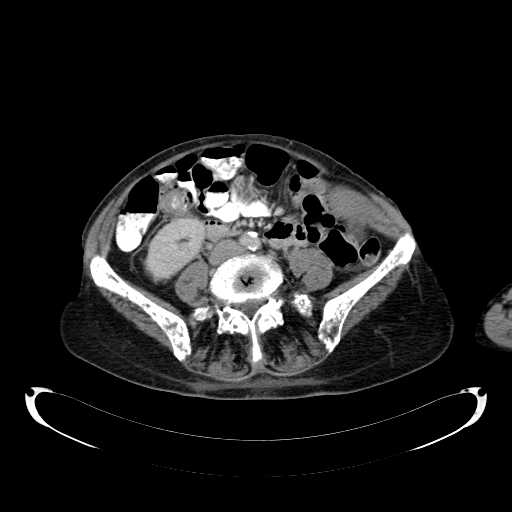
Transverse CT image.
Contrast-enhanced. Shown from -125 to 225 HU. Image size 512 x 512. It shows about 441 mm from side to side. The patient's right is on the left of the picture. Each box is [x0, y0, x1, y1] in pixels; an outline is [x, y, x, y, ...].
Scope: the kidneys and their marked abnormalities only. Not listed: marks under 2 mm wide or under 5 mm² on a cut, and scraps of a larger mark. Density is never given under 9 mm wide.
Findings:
Right kidney tissue: outline [178, 218, 194, 218, 198, 219, 204, 224, 204, 239, 202, 245, 196, 257, 177, 273, 164, 280, 155, 280, 151, 277, 147, 269, 148, 247, 157, 232, 163, 226]. No left kidney on this image.
No focal lesion is recorded in the right kidney on this cut.